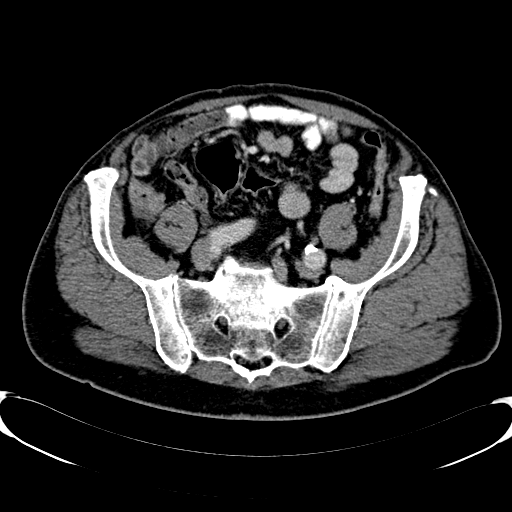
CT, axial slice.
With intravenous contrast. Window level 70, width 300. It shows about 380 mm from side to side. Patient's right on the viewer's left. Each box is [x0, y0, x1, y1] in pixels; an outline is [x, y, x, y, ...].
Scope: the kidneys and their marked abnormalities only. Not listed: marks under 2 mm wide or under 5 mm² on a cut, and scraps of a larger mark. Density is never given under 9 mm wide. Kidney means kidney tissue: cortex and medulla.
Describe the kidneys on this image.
No kidney is on this slice, which lies roughly 7 cm below the level of the kidneys.